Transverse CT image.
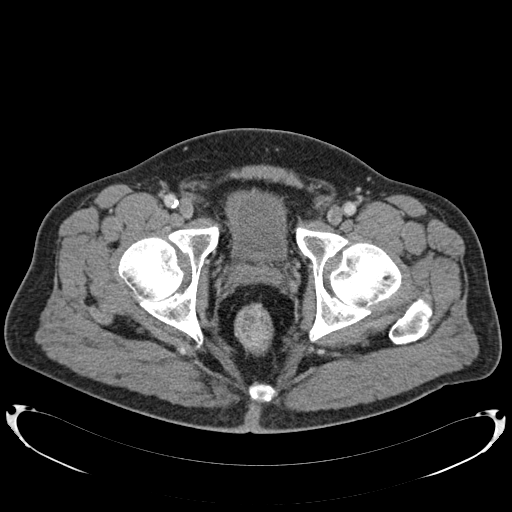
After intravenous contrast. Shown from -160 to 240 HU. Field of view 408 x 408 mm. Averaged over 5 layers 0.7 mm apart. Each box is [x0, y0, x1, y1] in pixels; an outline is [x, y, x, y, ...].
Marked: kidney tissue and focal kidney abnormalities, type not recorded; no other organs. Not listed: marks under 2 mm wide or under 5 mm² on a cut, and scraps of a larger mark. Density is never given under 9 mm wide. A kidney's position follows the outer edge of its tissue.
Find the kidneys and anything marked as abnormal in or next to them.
No kidney is on this slice, which lies about 14 cm below the level of the kidneys.